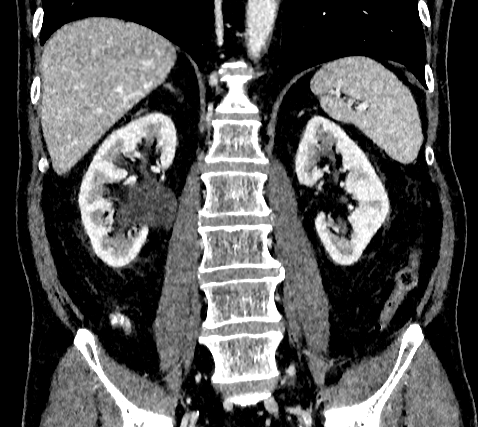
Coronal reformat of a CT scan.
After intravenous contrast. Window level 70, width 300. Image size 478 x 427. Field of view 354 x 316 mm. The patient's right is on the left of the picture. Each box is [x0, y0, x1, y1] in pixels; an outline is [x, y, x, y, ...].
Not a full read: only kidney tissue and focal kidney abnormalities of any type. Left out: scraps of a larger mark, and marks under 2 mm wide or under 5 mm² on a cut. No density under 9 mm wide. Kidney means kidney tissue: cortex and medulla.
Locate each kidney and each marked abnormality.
Right kidney tissue: [77, 110, 179, 271]. The left renal parenchyma is at [293, 113, 391, 268].
The left kidney shows no marked focal lesion here.